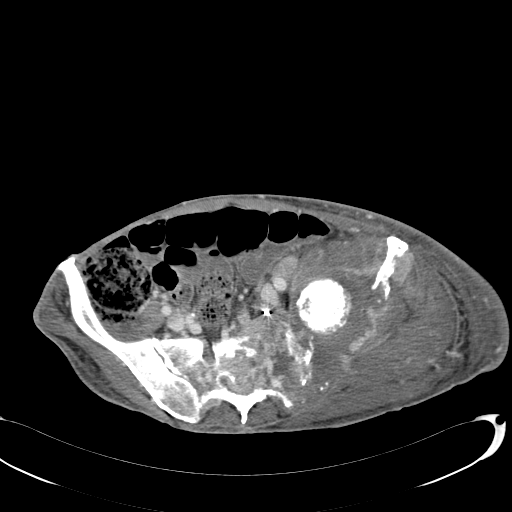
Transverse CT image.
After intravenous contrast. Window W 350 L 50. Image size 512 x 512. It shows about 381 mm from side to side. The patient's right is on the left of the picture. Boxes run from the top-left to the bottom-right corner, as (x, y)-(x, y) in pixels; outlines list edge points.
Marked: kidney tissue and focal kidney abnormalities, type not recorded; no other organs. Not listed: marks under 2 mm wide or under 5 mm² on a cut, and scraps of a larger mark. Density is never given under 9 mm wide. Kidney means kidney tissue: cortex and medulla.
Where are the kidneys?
This slice is roughly 5 cm below the level of the kidney and shows no kidney.
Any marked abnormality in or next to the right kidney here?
No.
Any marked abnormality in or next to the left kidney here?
No.